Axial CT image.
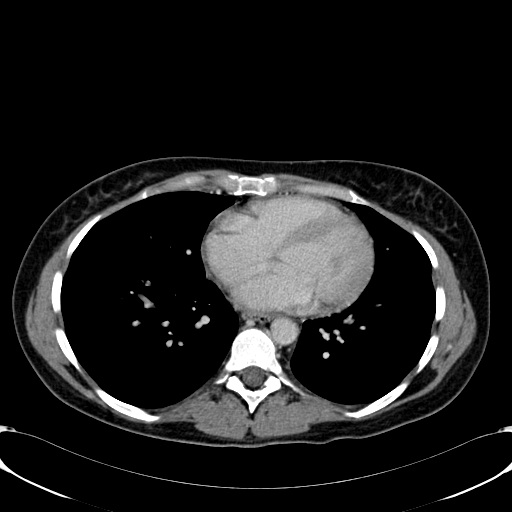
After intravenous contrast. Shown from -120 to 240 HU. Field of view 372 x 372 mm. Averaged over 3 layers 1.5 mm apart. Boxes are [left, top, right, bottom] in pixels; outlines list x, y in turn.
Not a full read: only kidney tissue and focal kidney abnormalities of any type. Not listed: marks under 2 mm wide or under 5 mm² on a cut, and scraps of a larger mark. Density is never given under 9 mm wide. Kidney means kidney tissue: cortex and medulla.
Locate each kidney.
This slice is roughly 7 cm above the level of the kidneys and shows no kidney.
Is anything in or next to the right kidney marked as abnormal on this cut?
No.
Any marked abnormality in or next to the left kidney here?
No.